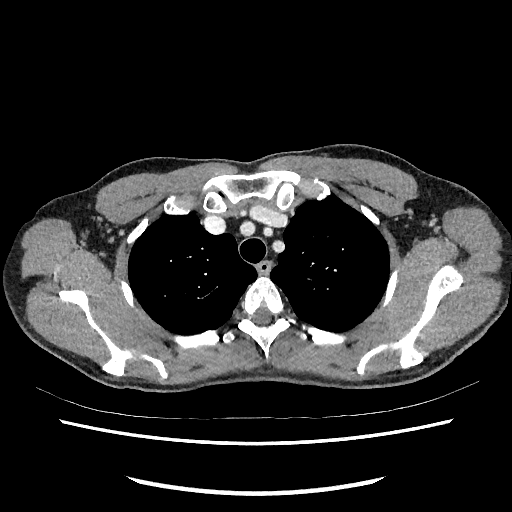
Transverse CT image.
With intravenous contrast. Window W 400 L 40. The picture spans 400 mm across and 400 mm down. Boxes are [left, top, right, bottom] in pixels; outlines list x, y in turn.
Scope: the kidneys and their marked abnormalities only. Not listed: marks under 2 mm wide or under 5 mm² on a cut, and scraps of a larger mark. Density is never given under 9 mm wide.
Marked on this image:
This slice is roughly 24 cm above the level of the kidneys and shows no kidney.